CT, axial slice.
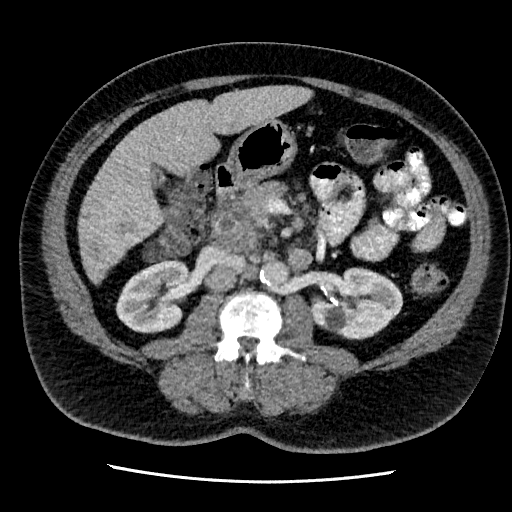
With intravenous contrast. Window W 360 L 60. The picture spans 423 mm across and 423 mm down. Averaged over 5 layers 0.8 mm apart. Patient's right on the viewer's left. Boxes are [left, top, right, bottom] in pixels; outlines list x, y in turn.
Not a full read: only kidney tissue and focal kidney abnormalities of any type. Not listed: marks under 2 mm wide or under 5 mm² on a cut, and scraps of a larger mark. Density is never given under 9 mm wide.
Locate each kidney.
Right kidney tissue: [114, 259, 190, 335], at the level of its mid portion. Left kidney tissue: in two parts, outline [316, 298, 334, 306, 332, 310, 329, 310, 327, 312, 328, 315, 325, 318, 328, 327, 327, 328, 321, 327, 316, 322, 314, 318, 313, 304] and outline [350, 269, 368, 270, 388, 278, 396, 284, 403, 296, 403, 306, 401, 312, 381, 332, 366, 339, 350, 339, 338, 333, 338, 329, 342, 328, 345, 324, 345, 315, 337, 306, 355, 309, 362, 303, 363, 300, 368, 297, 365, 295, 353, 294, 346, 287, 344, 276, 346, 271]; the slice crosses its mid portion.
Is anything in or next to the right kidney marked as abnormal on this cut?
No. The right kidney shows no marked focal lesion here.
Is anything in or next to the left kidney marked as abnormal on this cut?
Yes. The left kidney has a focal lesion of 2.0 x 1.7 cm, medial part, at [324, 307, 346, 333]; mean about 10 HU, darker than the nearby kidney tissue (about 130 HU).